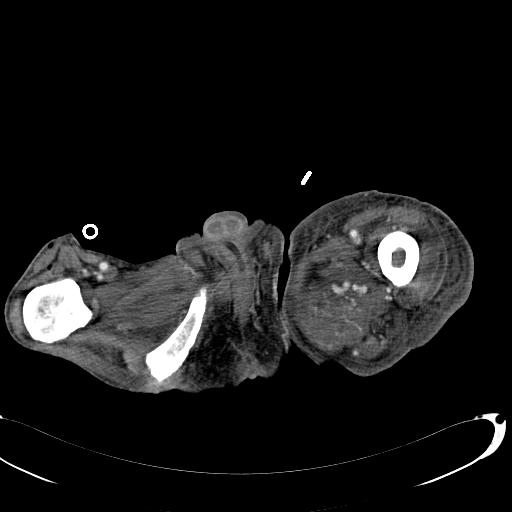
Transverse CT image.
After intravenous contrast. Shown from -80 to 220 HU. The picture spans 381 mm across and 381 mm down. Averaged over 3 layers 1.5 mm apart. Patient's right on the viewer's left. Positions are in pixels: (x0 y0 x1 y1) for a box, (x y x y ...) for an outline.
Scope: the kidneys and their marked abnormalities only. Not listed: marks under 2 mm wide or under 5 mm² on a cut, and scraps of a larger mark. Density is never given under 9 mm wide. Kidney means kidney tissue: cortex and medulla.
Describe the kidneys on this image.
The slice lies below the level of the kidney, by about 19 cm; no kidney tissue is cut.